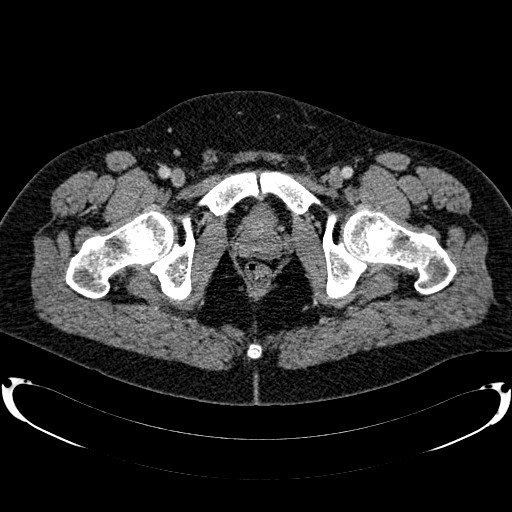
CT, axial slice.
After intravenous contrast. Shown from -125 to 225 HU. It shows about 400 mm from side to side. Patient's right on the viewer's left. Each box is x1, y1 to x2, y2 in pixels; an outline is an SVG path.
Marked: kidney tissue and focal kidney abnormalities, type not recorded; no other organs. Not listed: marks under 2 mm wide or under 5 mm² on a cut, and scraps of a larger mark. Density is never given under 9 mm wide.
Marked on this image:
The slice lies below the level of the kidneys, by roughly 21 cm; no kidney tissue is cut.